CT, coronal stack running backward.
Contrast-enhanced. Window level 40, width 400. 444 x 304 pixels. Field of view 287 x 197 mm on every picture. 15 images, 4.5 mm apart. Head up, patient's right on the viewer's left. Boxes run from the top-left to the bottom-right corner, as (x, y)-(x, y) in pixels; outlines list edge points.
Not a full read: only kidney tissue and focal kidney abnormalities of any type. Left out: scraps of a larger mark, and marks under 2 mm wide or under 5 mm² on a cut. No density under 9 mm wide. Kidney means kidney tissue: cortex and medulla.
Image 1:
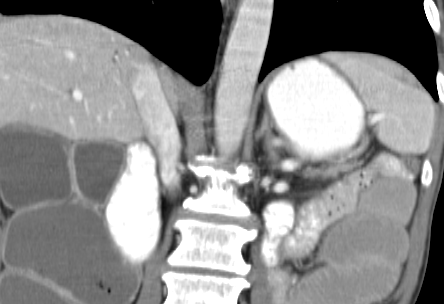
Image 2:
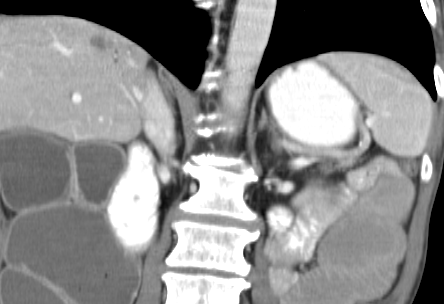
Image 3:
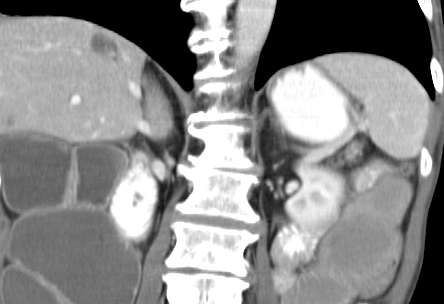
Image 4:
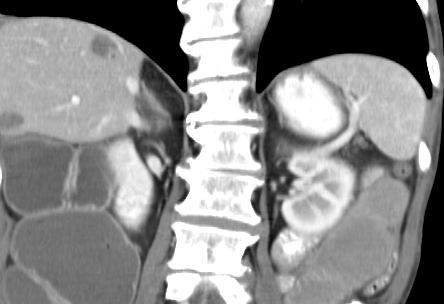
The left kidney comes into view on image 2. The right kidney comes into view on image 4. Image 4: right kidney (110, 138)-(152, 190) and left kidney (280, 149)-(355, 235). No abnormality is marked on images 1 to 4.
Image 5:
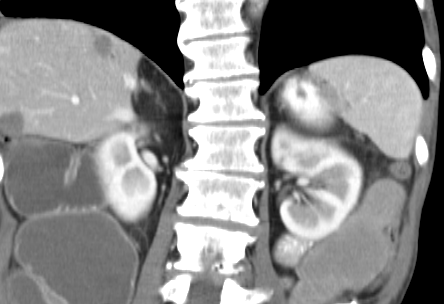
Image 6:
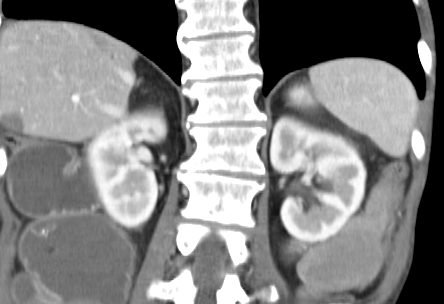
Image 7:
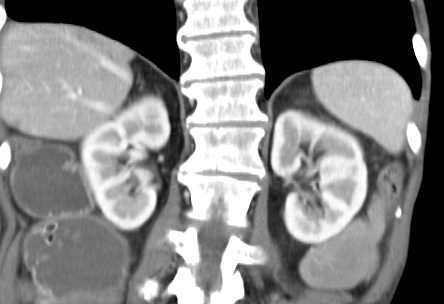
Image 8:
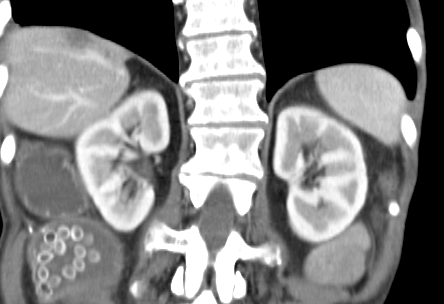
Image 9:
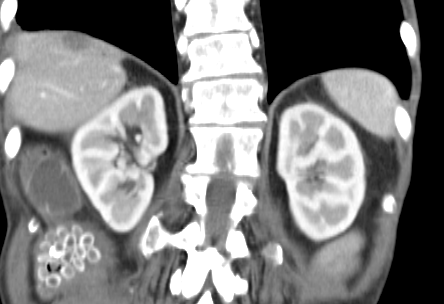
Image 5: right kidney (97, 128)-(158, 219) and left kidney (271, 129)-(363, 240). No abnormality is marked on images 5 to 9.
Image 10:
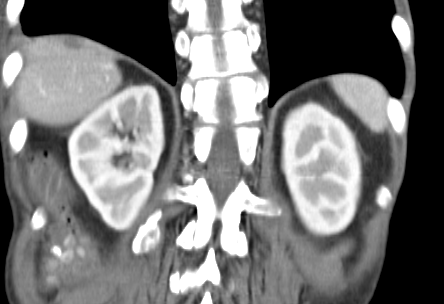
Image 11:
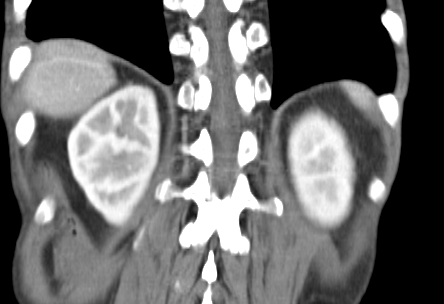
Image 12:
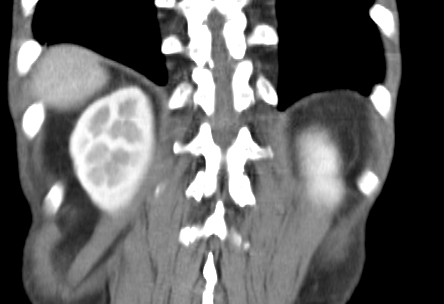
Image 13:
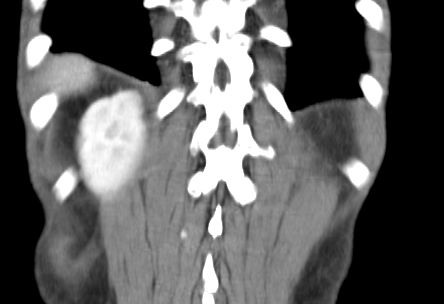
On image 13, right kidney (78, 90)-(145, 194). Images 10 to 13: no abnormality recorded. The left kidney ends on image 12.
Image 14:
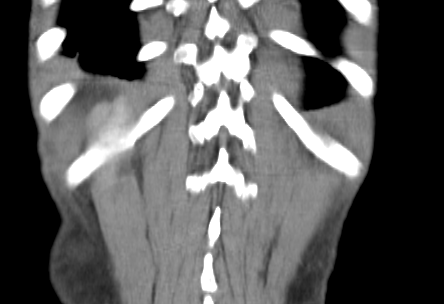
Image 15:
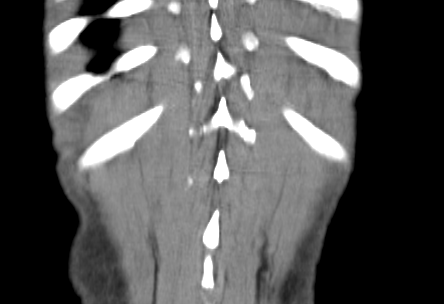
Images 14 to 15: no abnormality recorded. The right kidney ends on image 14.
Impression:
The right kidney measures about 9.5 cm from pole to pole (tissue volume about 120 mL), with no marked abnormalities.
Left kidney: about 9 cm long, about 110 mL of kidney tissue, no marked abnormalities.